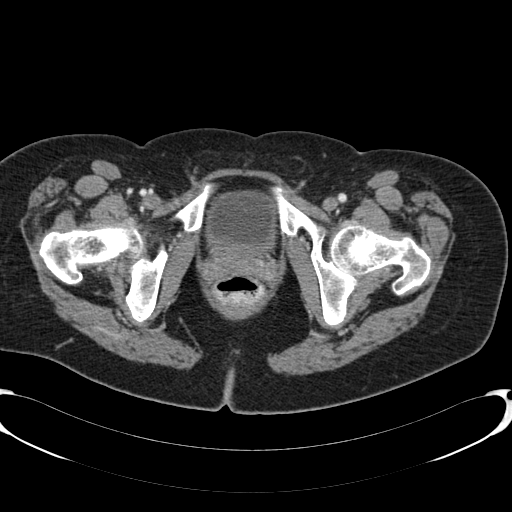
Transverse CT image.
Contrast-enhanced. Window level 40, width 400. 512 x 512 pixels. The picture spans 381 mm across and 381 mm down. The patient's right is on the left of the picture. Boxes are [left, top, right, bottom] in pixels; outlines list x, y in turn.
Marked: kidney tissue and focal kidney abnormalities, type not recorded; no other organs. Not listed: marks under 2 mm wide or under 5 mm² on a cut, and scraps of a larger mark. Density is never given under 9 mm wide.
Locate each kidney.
The slice lies below the level of the kidneys, by roughly 18 cm; no kidney tissue is cut.
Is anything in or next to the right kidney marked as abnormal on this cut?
No.
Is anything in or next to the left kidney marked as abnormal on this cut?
No.